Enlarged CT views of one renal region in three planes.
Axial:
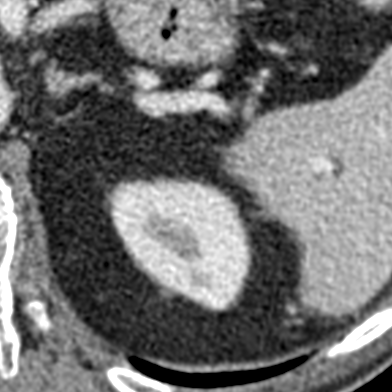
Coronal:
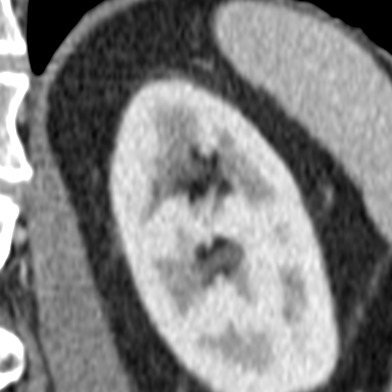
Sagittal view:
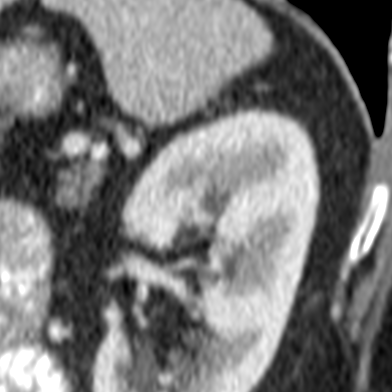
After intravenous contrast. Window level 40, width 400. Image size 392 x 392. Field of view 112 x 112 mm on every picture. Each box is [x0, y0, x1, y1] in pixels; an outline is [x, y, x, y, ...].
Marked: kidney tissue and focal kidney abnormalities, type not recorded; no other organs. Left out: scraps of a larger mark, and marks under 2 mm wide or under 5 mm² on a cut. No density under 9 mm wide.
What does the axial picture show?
Left kidney tissue: outline [130, 181, 203, 183, 208, 189, 213, 189, 227, 197, 230, 205, 235, 208, 241, 222, 244, 241, 249, 244, 249, 272, 244, 275, 241, 281, 241, 289, 235, 300, 226, 306, 205, 306, 196, 303, 182, 297, 175, 290, 160, 286, 159, 282, 147, 273, 142, 265, 135, 261, 127, 243, 122, 240, 116, 226, 116, 218, 111, 215, 111, 195, 122, 184], cut through its upper pole.
No focal abnormality is marked in the left kidney on this image.
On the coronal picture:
Left kidney tissue: outline [164, 75, 178, 75, 183, 79, 191, 80, 205, 90, 213, 91, 221, 100, 235, 107, 244, 119, 251, 123, 255, 130, 263, 135, 264, 140, 271, 145, 279, 156, 280, 162, 287, 166, 289, 174, 298, 187, 302, 204, 311, 219, 314, 235, 318, 240, 322, 254, 334, 301, 338, 332, 338, 355, 333, 373, 324, 385, 310, 391, 214, 391, 198, 377, 192, 375, 170, 350, 157, 332, 135, 288, 129, 262, 122, 250, 118, 236, 117, 220, 110, 191, 110, 176, 123, 115, 128, 108, 133, 93, 145, 81, 154, 80].
No focal abnormality is recorded in the left kidney on this cut.
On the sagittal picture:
Left kidney tissue: in two parts, outline [112, 323, 120, 325, 131, 346, 134, 369, 142, 379, 146, 391, 95, 391, 94, 390, 96, 358, 100, 345] and outline [246, 110, 270, 111, 289, 118, 302, 127, 312, 145, 318, 175, 319, 195, 314, 225, 310, 240, 306, 246, 297, 291, 292, 299, 287, 323, 282, 330, 273, 359, 251, 391, 165, 391, 168, 376, 193, 375, 205, 362, 206, 349, 211, 336, 205, 316, 206, 296, 215, 281, 229, 272, 228, 266, 224, 265, 217, 268, 214, 264, 214, 251, 219, 233, 219, 218, 222, 209, 228, 204, 220, 198, 213, 197, 194, 208, 168, 244, 162, 248, 139, 243, 130, 236, 124, 224, 125, 208, 138, 180, 155, 160, 156, 156, 169, 143, 183, 133, 191, 132, 206, 124] (partly outside the picture).
The left kidney shows no marked focal abnormality here.